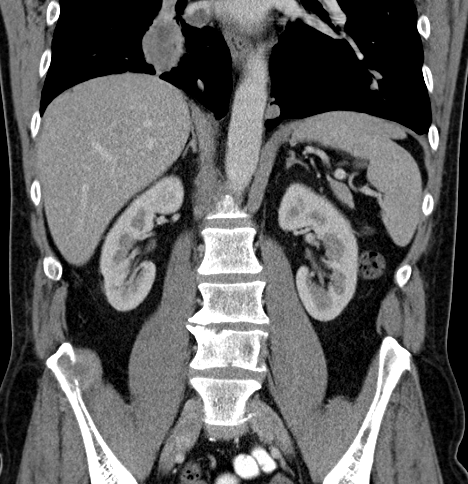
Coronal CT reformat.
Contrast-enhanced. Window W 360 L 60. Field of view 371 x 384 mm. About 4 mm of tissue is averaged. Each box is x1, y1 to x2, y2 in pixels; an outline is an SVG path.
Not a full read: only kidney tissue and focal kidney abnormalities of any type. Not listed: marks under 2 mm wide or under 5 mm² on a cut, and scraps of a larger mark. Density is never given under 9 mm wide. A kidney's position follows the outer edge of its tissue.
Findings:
Right kidney tissue: outline M168 177H177L181 183L184 194L181 207L171 214L158 213L154 218L153 229L144 235L135 244L128 256V257L132 261L128 267V276L130 278H139L141 276L140 263L144 261H150L155 266L154 284L147 296L134 309L129 312L119 311L115 309L107 299L103 289L105 279L99 269L101 264V250L105 244L108 234L113 225L134 200L160 181Z. Left kidney tissue: outline M292 184L305 186L327 199L338 211L345 216L356 238L359 257L356 266V274L358 279L356 290L345 309L331 321L323 322L317 320L308 313L304 307L296 286V273L301 266H305L311 271L316 272L311 279V280L325 290L328 289L332 280L330 278L333 273L328 267L329 259L325 255L326 246L316 237L311 227L305 226L296 230H286L281 228L279 225V209L283 197L288 188Z.
No focal abnormality is recorded in the left kidney on this cut.